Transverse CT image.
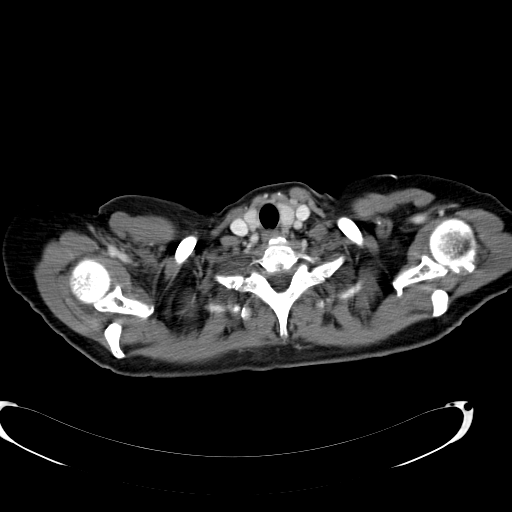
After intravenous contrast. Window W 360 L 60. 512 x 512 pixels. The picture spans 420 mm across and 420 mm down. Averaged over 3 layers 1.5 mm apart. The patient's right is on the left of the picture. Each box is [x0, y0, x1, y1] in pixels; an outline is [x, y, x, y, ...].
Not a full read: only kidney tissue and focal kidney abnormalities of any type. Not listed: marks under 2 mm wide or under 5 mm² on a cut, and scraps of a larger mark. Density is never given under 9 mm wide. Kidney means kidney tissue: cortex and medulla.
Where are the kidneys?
This slice is about 25 cm above the level of the kidneys and shows no kidney.
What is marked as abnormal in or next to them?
None.